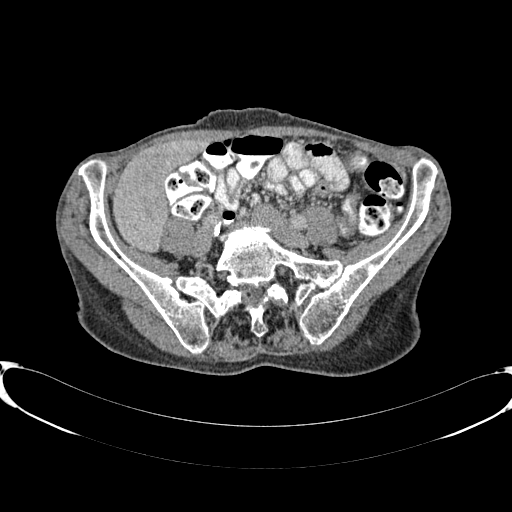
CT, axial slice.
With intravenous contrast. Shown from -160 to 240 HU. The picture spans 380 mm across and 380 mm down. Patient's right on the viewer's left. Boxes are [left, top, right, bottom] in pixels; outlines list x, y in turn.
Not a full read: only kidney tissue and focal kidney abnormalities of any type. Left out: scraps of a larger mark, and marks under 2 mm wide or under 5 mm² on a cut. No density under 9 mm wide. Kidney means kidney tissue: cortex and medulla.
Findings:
The slice lies below the level of the kidneys, by about 5 cm; no kidney tissue is cut.